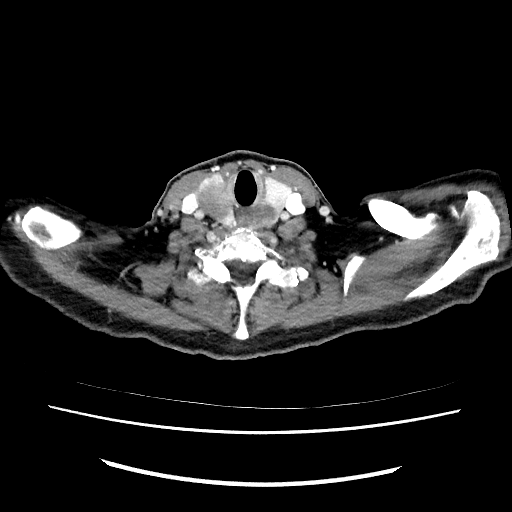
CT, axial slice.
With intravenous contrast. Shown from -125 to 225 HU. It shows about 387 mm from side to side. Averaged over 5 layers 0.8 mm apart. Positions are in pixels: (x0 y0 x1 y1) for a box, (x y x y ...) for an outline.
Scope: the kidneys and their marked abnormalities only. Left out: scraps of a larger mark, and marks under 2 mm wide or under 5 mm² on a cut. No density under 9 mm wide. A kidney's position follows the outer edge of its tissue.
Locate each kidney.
This slice is roughly 30 cm above the level of the kidney and shows no kidney.
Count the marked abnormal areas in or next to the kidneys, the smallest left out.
None.